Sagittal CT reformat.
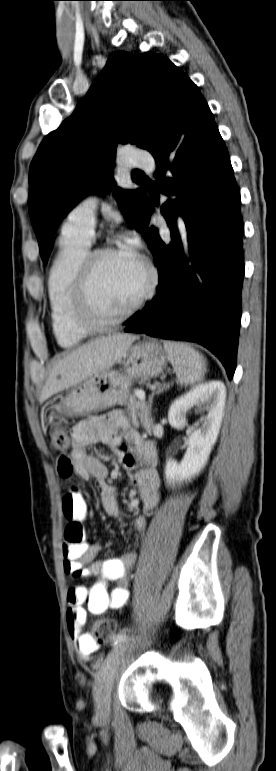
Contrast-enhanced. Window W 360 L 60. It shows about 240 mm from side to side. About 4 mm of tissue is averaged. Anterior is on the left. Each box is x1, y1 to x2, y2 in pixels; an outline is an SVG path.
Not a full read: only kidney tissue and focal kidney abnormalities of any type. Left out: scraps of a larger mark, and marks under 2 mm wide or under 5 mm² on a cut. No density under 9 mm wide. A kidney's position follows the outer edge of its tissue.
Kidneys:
The left renal parenchyma is at x1=162 y1=378 x2=229 y2=488.
The left kidney shows no marked abnormality here.